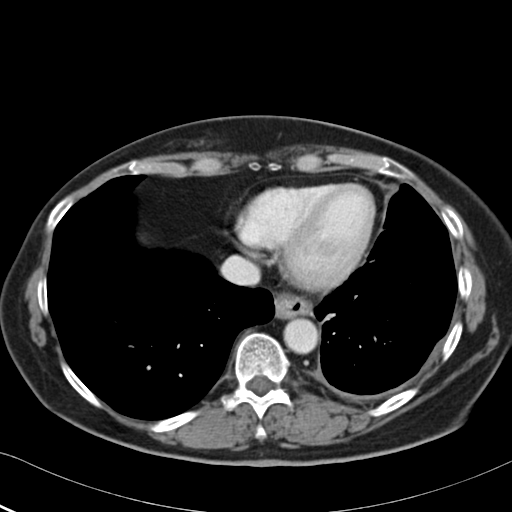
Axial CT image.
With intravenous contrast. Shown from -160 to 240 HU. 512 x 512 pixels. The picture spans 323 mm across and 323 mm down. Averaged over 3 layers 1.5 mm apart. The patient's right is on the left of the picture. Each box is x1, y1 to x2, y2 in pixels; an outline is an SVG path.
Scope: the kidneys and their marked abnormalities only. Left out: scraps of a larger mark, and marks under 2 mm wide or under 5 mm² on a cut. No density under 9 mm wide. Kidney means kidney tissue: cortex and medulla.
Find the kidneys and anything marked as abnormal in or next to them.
The slice lies above the level of the kidneys, by roughly 7 cm; no kidney tissue is cut.